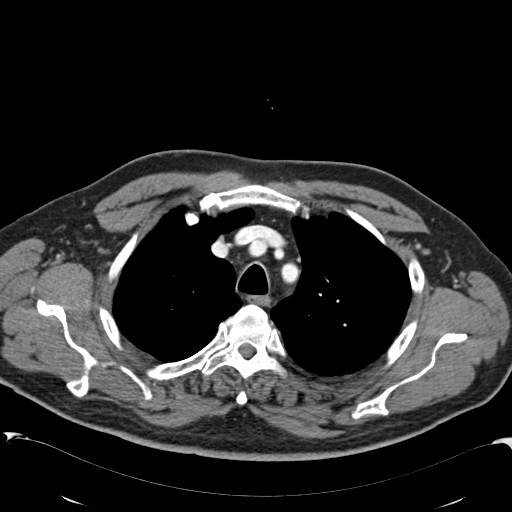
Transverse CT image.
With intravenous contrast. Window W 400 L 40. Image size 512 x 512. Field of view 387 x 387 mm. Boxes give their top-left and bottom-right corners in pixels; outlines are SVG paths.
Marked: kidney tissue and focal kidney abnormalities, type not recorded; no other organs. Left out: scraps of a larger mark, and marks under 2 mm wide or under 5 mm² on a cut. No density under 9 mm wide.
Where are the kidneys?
No kidney is on this slice, which lies roughly 21 cm above the level of the kidneys.
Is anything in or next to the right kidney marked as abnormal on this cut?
No.
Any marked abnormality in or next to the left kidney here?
No.